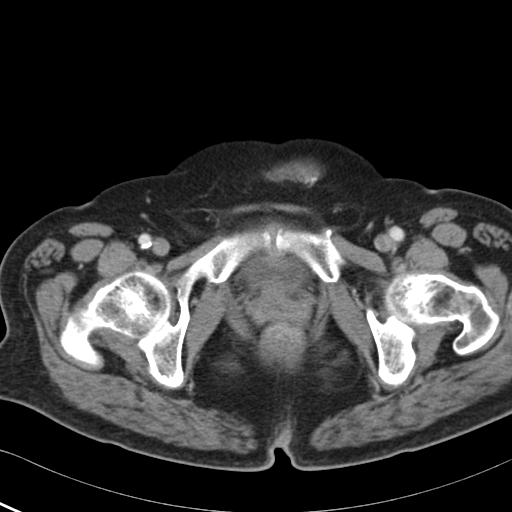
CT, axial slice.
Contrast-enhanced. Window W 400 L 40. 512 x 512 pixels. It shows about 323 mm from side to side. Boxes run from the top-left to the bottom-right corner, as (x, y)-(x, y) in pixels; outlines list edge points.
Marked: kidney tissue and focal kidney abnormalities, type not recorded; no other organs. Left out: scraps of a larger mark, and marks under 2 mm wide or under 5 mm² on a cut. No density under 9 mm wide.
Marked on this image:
The slice lies below the level of the kidneys, by about 17 cm; no kidney tissue is cut.